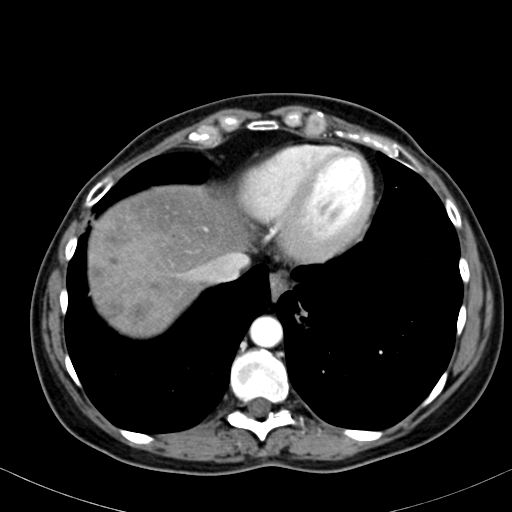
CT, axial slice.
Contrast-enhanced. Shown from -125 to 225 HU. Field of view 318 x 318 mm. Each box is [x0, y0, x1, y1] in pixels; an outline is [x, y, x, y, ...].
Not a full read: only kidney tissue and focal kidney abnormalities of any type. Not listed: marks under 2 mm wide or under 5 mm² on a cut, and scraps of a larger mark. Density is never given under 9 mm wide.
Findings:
This slice is about 5 cm above the level of the kidneys and shows no kidney.